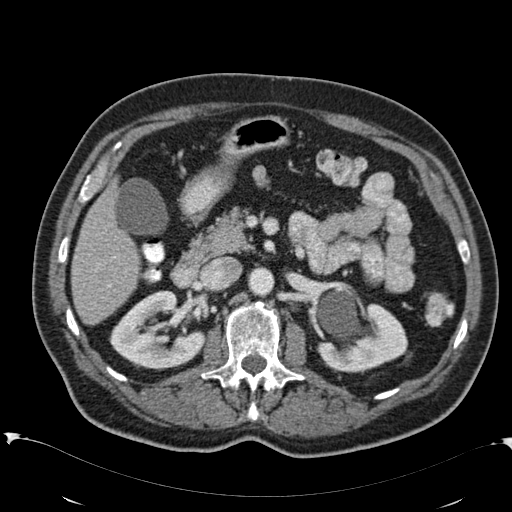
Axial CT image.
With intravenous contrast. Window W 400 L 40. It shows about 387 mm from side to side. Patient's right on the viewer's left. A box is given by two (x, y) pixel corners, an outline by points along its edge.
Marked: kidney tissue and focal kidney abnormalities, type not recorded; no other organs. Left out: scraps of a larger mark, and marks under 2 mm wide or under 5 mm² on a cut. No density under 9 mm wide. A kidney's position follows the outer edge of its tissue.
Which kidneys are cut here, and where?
Right kidney tissue: (109, 289)-(208, 371), at the level of its middle third. The left renal parenchyma is at (317, 302)-(409, 374), at the level of its middle third.
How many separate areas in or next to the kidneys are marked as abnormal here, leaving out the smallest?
None.
No focal abnormality is marked in either kidney on this image.